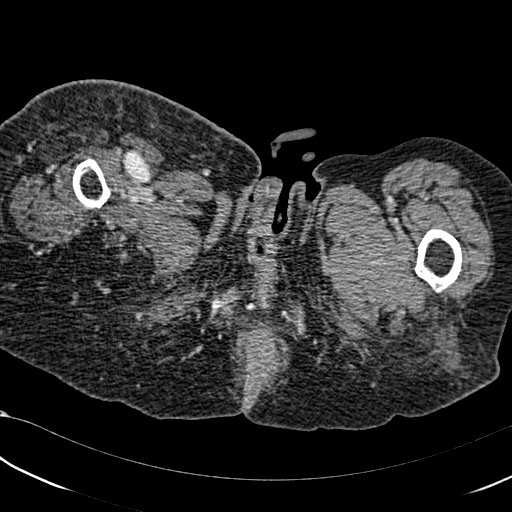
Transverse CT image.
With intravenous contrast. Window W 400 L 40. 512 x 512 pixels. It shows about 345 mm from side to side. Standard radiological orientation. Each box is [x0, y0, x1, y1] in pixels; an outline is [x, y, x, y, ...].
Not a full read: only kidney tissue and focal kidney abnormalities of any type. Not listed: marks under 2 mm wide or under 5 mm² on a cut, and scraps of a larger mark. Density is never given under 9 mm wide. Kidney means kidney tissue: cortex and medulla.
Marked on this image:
The slice lies below the level of the kidney, by roughly 26 cm; no kidney tissue is cut.